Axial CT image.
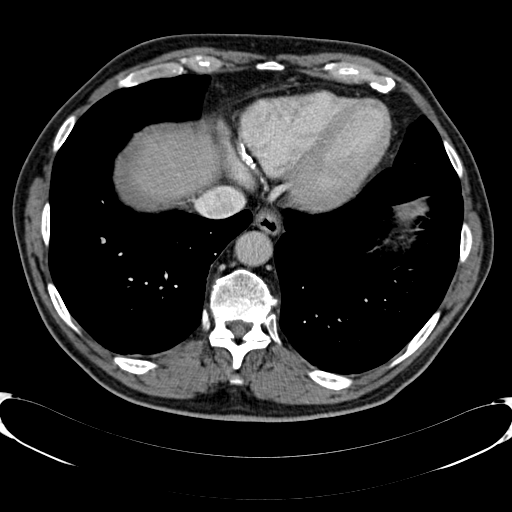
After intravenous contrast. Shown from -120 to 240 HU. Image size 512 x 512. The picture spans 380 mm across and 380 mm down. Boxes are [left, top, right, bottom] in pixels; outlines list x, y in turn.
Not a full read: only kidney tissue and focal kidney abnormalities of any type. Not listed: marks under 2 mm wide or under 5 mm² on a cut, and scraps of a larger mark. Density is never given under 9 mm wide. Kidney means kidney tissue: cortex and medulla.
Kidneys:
The slice lies above the level of the kidneys, by roughly 6 cm; no kidney tissue is cut.